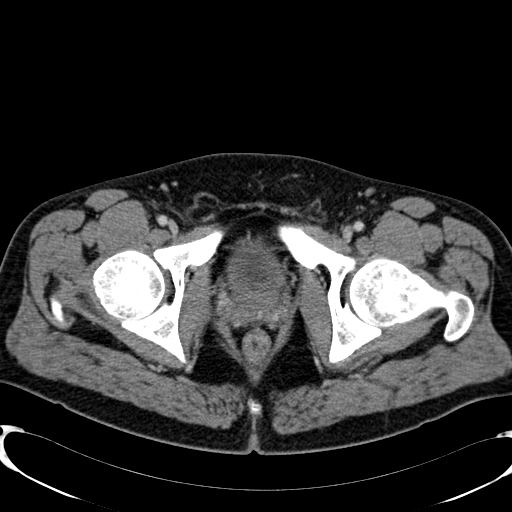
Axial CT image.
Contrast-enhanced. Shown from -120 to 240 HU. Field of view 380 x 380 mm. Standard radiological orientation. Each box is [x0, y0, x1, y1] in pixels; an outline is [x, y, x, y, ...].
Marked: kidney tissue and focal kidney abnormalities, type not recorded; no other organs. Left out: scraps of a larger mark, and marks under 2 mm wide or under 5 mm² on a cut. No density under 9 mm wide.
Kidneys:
This slice is roughly 23 cm below the level of the kidneys and shows no kidney.